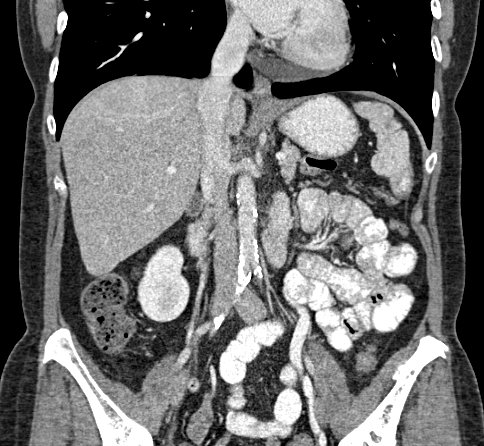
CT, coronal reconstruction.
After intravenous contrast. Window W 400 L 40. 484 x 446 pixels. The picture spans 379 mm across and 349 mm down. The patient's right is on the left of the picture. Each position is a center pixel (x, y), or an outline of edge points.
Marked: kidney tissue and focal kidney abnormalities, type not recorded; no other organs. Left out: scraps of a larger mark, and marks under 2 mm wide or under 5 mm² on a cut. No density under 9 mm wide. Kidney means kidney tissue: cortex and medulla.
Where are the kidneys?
Right kidney tissue: outline (163, 248) (177, 248) (180, 250) (183, 257) (183, 264) (181, 266) (180, 270) (184, 279) (188, 282) (187, 285) (189, 291) (187, 304) (182, 313) (173, 320) (170, 320) (168, 322) (160, 322) (149, 318) (145, 313) (140, 297) (141, 283) (144, 274) (157, 253). The left kidney is not seen on this cut.
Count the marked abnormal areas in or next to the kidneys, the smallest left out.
None.
The right kidney shows no marked lesion here.